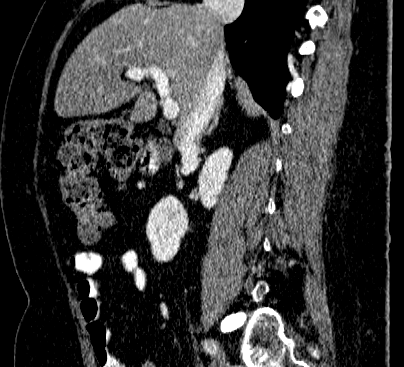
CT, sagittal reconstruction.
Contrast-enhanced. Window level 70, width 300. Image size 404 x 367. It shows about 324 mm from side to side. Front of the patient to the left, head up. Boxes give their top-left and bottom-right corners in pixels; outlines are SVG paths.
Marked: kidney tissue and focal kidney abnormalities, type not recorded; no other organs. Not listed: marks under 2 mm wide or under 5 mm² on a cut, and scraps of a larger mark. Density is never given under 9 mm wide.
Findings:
Right kidney tissue: in two parts, outline M166 197H173L184 206V215L186 217L187 216V226L184 228L181 238L177 242V246L174 249L172 256L168 260L163 261L153 256V253L150 248V241L147 235V228L151 220L152 212L157 204H159Z and outline M221 148L226 150H231L230 172L227 177L226 187L223 189L224 193H221L211 206H206L200 193L202 170L206 161L210 159L214 153Z.
No focal abnormality is recorded in the right kidney on this cut.